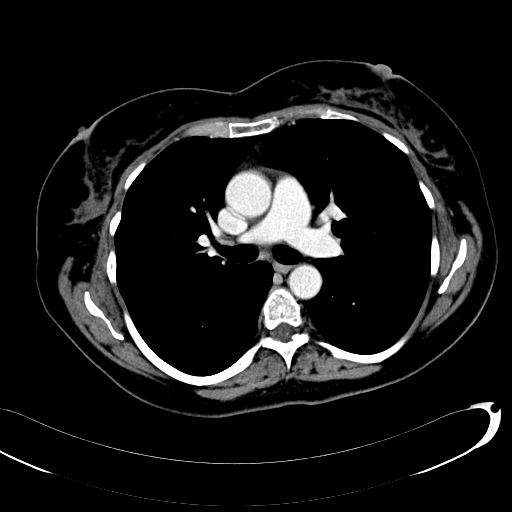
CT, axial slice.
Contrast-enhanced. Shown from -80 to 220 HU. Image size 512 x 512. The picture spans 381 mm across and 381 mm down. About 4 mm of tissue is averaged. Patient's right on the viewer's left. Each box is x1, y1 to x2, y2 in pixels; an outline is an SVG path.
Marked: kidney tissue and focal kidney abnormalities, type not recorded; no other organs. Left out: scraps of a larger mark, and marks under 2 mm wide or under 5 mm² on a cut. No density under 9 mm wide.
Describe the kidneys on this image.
No kidney is on this slice, which lies about 17 cm above the level of the kidneys.